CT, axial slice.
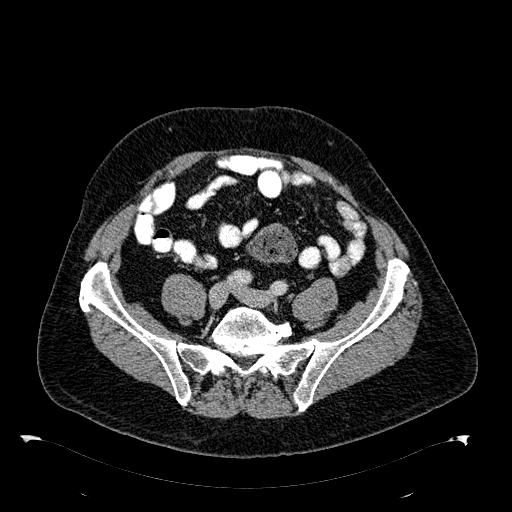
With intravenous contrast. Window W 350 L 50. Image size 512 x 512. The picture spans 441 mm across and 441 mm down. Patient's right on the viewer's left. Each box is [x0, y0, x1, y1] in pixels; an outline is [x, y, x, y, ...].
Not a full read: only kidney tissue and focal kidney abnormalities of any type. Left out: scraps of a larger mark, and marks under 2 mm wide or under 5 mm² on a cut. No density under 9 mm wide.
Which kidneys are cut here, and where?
This slice is roughly 8 cm below the level of the kidneys and shows no kidney.
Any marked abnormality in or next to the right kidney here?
No.
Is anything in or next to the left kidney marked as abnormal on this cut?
No.